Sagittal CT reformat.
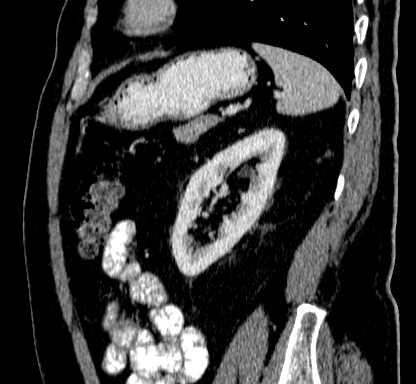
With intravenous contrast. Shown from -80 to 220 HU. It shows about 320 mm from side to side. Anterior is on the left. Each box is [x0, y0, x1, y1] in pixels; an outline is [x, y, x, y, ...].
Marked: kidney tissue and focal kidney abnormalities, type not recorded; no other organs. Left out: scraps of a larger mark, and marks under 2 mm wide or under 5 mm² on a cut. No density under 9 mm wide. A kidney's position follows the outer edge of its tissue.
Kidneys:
Left kidney tissue: outline [263, 129, 279, 129, 285, 135, 286, 138, 285, 150, 283, 152, 282, 160, 277, 171, 277, 177, 274, 182, 274, 190, 267, 196, 253, 226, 244, 233, 227, 253, 218, 261, 215, 261, 199, 273, 195, 275, 187, 275, 176, 263, 175, 256, 172, 250, 172, 236, 179, 215, 180, 201, 185, 193, 188, 183, 191, 180, 191, 177, 201, 166, 208, 162, 213, 156, 215, 156, 228, 146, 240, 140, 243, 140].
No focal abnormality is marked in the left kidney on this image.